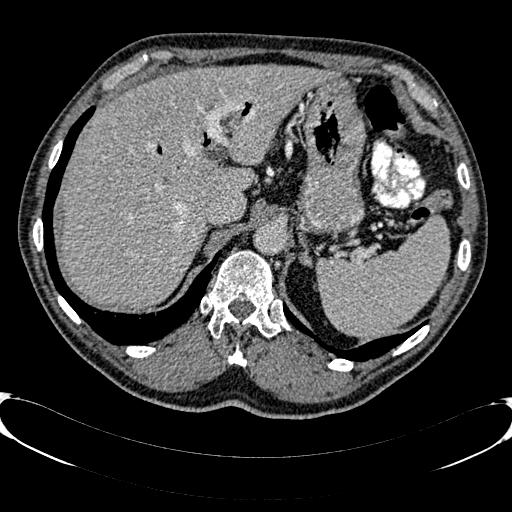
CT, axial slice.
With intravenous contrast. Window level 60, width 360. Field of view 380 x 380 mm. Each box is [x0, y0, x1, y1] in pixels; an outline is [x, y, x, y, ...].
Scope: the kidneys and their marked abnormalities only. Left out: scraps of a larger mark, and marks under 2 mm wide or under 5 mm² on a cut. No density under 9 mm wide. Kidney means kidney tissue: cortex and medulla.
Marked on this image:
This slice is less than 3 cm above the level of the kidneys and shows no kidney.